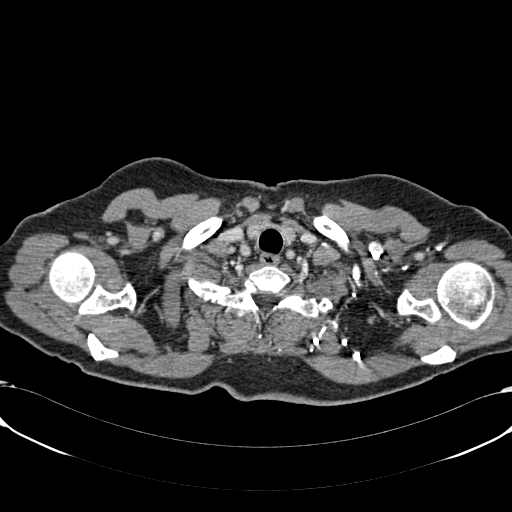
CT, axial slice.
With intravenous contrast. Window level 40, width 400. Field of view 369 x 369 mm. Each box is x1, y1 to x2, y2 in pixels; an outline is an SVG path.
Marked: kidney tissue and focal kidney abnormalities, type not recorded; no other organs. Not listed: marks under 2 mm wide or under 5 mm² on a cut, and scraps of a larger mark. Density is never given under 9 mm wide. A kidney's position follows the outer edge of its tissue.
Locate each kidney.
The slice lies above the level of the kidneys, by about 24 cm; no kidney tissue is cut.
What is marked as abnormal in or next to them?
None.